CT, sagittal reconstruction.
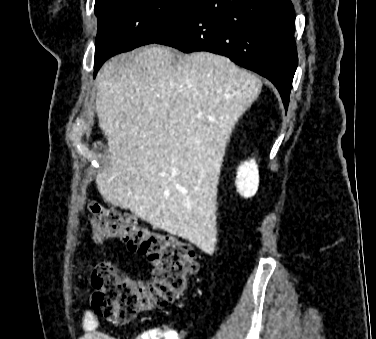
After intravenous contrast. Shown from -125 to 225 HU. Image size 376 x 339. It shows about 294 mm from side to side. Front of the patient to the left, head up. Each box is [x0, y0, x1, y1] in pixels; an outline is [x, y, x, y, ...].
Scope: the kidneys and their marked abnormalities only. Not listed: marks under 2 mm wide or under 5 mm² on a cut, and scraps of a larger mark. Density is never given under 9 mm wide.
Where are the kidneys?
The right renal parenchyma is at [234, 157, 260, 200].
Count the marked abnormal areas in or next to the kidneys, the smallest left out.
None.
The right kidney shows no marked focal abnormality here.